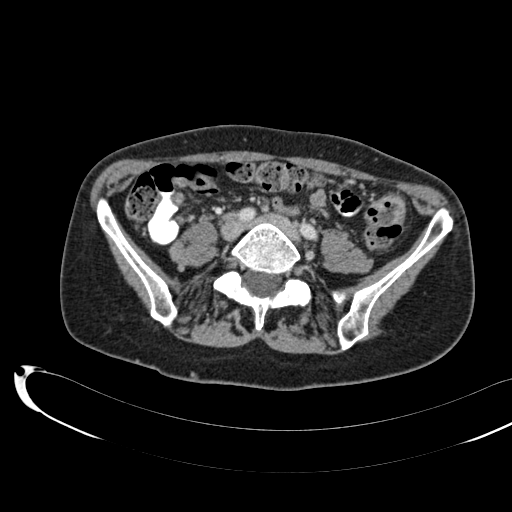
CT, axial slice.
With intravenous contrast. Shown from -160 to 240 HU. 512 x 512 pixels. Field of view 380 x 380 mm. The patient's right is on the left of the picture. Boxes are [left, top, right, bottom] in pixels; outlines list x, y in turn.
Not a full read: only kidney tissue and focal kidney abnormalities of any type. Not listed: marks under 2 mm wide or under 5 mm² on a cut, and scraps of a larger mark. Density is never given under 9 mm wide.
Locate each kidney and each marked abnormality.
No kidney is on this slice, which lies about 6 cm below the level of the kidneys.